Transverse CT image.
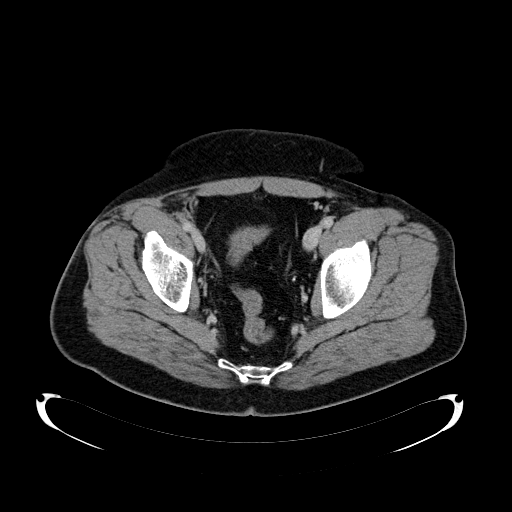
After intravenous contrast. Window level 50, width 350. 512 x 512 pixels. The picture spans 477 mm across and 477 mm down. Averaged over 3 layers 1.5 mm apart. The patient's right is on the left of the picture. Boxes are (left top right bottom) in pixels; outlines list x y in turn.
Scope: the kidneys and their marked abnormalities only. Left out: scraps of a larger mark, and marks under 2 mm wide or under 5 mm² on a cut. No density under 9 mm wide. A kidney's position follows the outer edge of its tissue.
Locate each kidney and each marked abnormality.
The slice lies below the level of the kidneys, by roughly 17 cm; no kidney tissue is cut.